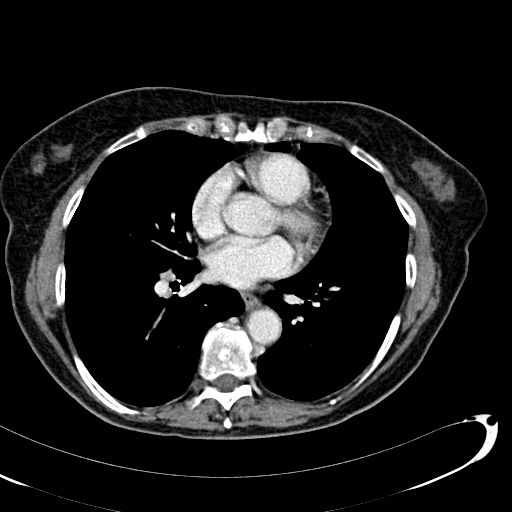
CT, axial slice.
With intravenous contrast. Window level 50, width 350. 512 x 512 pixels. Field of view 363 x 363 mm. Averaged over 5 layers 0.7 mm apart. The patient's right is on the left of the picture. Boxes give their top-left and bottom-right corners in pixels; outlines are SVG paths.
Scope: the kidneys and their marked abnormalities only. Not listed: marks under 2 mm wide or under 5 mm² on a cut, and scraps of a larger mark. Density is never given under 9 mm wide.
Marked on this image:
The slice lies above the level of the kidneys, by roughly 11 cm; no kidney tissue is cut.